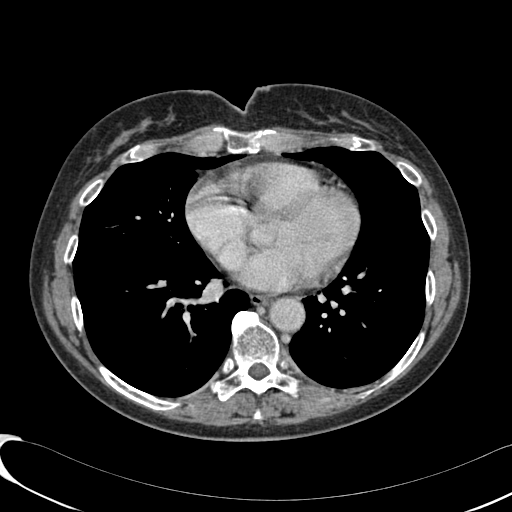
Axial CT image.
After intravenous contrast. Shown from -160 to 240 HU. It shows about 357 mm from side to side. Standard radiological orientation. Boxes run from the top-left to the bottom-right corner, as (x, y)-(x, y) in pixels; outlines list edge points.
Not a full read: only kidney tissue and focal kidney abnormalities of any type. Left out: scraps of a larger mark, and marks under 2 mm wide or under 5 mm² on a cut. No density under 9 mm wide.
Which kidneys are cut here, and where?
The slice lies above the level of the kidneys, by roughly 10 cm; no kidney tissue is cut.
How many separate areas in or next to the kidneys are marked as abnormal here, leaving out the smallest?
None.